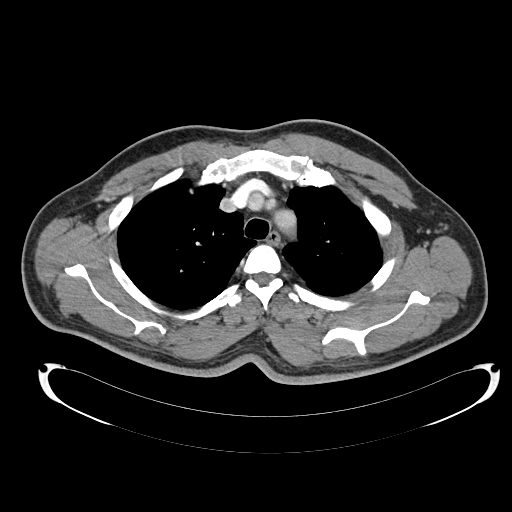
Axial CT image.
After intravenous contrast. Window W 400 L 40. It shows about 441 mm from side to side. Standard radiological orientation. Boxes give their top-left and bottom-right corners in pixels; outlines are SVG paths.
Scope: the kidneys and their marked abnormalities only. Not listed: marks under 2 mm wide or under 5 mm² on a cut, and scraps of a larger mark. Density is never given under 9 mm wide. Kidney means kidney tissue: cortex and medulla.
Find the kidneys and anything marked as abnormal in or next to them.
No kidney is on this slice, which lies about 19 cm above the level of the kidneys.